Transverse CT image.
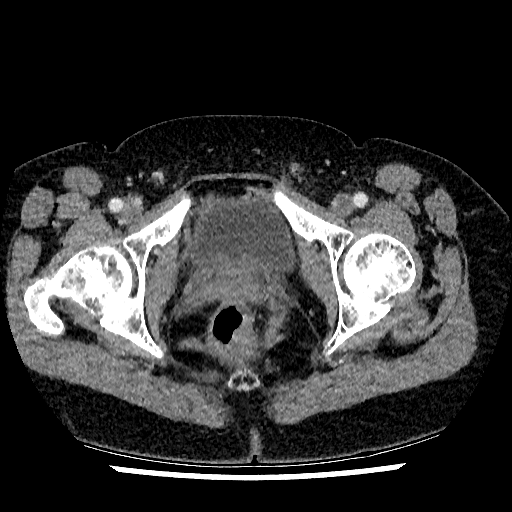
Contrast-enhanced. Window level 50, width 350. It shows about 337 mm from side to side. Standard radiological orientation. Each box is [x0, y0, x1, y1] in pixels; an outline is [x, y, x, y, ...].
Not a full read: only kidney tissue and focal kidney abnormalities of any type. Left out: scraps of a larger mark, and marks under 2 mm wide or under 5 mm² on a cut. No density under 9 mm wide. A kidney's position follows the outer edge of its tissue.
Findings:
The slice lies below the level of the kidneys, by roughly 18 cm; no kidney tissue is cut.